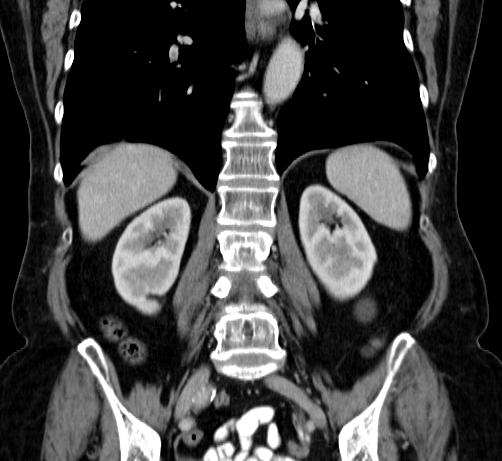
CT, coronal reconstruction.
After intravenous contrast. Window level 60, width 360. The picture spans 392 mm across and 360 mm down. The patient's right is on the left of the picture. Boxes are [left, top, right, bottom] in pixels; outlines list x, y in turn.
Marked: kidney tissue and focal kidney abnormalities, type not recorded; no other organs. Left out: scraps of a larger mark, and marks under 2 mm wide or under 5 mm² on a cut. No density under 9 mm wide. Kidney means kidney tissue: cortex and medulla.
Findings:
Right kidney tissue: outline [176, 197, 184, 198, 188, 203, 190, 210, 188, 237, 184, 246, 183, 253, 180, 258, 178, 274, 170, 289, 165, 295, 152, 295, 148, 297, 149, 301, 160, 304, 158, 309, 152, 313, 143, 312, 128, 303, 120, 295, 116, 288, 112, 272, 112, 260, 114, 258, 117, 242, 124, 233, 126, 227, 138, 215, 159, 202, 169, 198]. Left kidney tissue: outline [313, 185, 323, 186, 330, 190, 341, 198, 357, 213, 364, 227, 367, 230, 367, 233, 370, 236, 376, 251, 376, 262, 371, 277, 362, 291, 351, 298, 337, 298, 333, 296, 314, 273, 307, 259, 307, 255, 303, 246, 299, 229, 300, 200, 304, 191, 309, 186].
[{"finding": "focal abnormality", "kidney": "left", "site": "lower pole", "size": "1.9 x 1.7 cm", "density": "mean about 5 HU, close to water in density", "location": "[354, 297, 376, 322]"}]